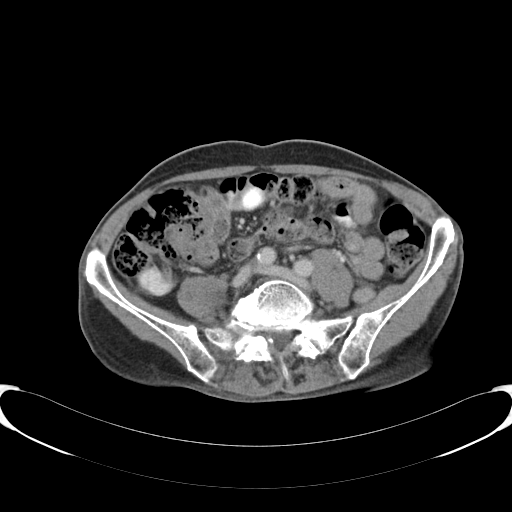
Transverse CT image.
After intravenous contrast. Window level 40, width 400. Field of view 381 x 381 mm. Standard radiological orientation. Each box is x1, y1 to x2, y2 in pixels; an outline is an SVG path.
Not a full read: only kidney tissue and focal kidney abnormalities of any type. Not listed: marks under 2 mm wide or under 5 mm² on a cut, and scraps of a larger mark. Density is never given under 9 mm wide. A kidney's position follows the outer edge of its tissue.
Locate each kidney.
No kidney is on this slice, which lies less than 3 cm below the level of the kidneys.
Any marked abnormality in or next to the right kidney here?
No.
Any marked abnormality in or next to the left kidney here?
No.